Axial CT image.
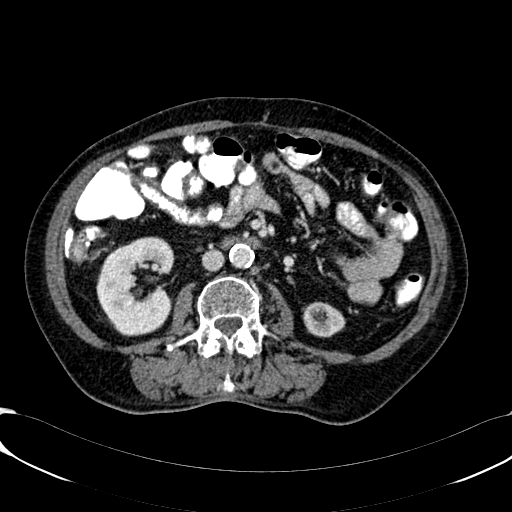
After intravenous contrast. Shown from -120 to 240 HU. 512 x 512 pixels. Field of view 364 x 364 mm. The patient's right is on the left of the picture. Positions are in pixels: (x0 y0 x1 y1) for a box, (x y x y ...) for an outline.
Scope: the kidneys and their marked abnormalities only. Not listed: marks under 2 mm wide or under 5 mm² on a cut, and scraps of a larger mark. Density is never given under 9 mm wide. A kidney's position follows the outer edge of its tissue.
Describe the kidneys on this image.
Right kidney (95 236 175 336); the slice crosses its mid portion. Left kidney (302 301 347 338), cut through its lower pole.
No lesion is recorded in either kidney on this cut.